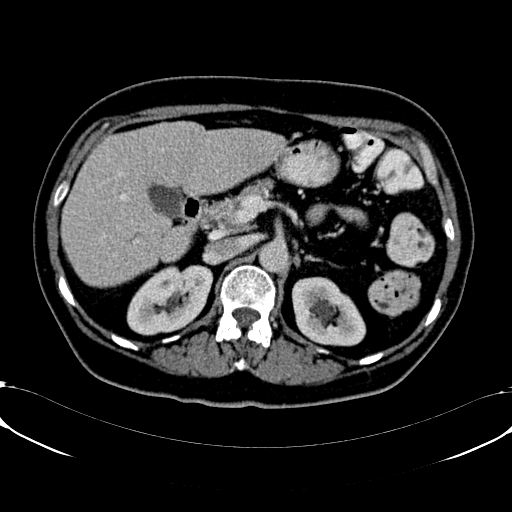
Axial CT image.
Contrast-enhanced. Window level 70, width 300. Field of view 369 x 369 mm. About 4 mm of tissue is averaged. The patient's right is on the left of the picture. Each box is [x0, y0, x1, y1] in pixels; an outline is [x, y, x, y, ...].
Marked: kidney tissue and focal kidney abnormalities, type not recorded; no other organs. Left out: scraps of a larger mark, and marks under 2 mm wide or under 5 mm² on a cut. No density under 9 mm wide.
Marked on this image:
Right kidney tissue: outline [190, 265, 206, 267, 212, 273, 213, 276, 213, 285, 207, 298, 206, 304, 200, 314, 186, 327, 174, 332, 159, 333, 153, 336, 141, 335, 134, 332, 127, 325, 127, 310, 131, 300, 142, 286, 150, 278, 168, 267, 176, 267, 181, 272]. Left kidney tissue: outline [316, 277, 326, 278, 333, 281, 339, 287, 341, 292, 347, 295, 358, 308, 366, 327, 366, 333, 362, 341, 352, 346, 328, 346, 312, 341, 301, 332, 298, 327, 295, 316, 292, 298, 293, 287, 301, 279], at the level of its upper pole.
No lesion is recorded in the left kidney on this cut.